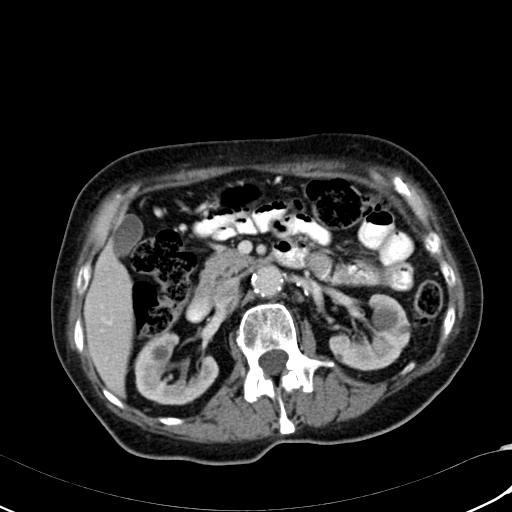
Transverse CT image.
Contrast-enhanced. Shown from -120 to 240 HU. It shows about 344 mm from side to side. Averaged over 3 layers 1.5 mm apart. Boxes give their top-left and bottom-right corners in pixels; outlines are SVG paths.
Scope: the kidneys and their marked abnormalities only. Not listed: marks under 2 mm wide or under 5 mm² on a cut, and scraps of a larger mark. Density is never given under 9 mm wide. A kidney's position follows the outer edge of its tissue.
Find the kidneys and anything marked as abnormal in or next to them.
Right kidney tissue: outline M162 334H173L176 335L178 339L177 345L169 354L167 350L160 346L157 347L154 350L153 353L154 356L158 359H162L166 357L167 358L163 368L162 376L167 379L171 384L176 387H182L188 385L202 368L206 357H211L214 359L219 368V374L211 385L196 399L184 405L159 404L161 403L146 397L137 388L135 362L138 355L150 340L159 337Z. Left kidney tissue: outline M375 295L390 296L402 307L409 321V326H405L402 329V330L404 332H411V338L408 344L403 349L400 356L391 365L386 366L382 369L375 370H360L351 368L341 362L343 359V357L340 354L334 355L331 351L329 347V340L332 337L337 335H344L347 336L351 341H359L362 338L370 340L372 338L373 327H376L379 330L388 331L393 328L397 323L398 318L397 313L395 311H391L389 309L385 308L380 309L374 313L373 312L369 305V300L372 296Z, at the level of its interpolar region.
- The right kidney has a focal lesion of 10 mm, anterior part, at x1=152 y1=345 x2=169 y2=360.
- The left kidney has a focal lesion of 6 mm, medial part, at x1=334 y1=353 x2=344 y2=363.
- Focal lesion of the left kidney, anterior part, 18 mm, at x1=370 y1=307 x2=399 y2=332; attenuation near 30 HU, hypodense to the adjacent parenchyma (110 HU).
- The left kidney has a focal lesion of 6 mm, lateral part, at x1=401 y1=325 x2=412 y2=333.